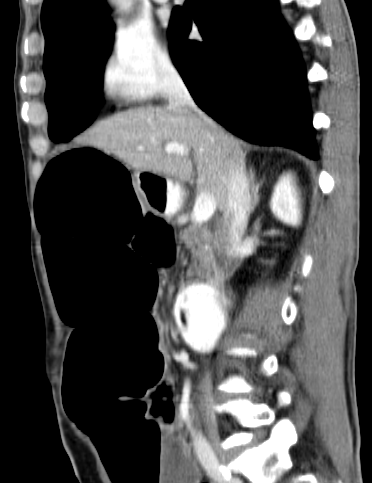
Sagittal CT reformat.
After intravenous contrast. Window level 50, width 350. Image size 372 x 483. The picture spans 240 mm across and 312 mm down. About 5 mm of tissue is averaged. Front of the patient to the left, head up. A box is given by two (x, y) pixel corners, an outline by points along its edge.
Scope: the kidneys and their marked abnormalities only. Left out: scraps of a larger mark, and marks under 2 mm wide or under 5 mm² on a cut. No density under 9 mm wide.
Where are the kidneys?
Right kidney tissue: (269, 174)-(303, 227).
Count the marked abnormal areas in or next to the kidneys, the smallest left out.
None.
No focal abnormality is marked in the right kidney on this image.